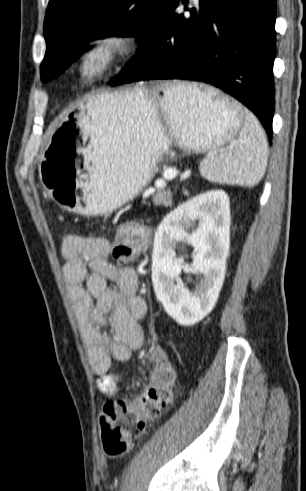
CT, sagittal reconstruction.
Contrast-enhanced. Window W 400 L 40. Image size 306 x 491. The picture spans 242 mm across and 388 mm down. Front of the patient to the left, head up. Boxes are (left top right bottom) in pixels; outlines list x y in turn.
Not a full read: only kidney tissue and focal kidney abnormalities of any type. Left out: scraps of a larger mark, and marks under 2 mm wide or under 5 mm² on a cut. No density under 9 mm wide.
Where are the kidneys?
Left kidney tissue: outline (209 190 223 190 227 192 229 197 231 221 230 248 227 261 227 271 225 273 223 286 220 289 218 299 213 309 197 324 194 324 192 326 181 326 167 315 161 303 157 300 156 294 154 292 154 287 152 283 154 236 156 234 158 226 163 218 169 212 198 193 206 192).
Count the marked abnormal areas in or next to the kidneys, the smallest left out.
One.
14 mm lesion of the left kidney, anterior interpolar region, at (173 240 189 257); mean about 0 HU, near water density.